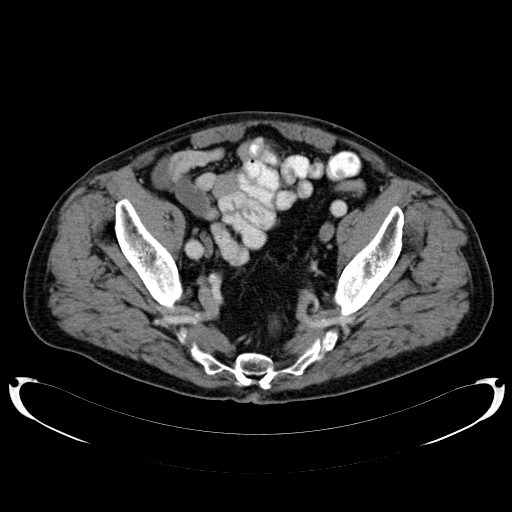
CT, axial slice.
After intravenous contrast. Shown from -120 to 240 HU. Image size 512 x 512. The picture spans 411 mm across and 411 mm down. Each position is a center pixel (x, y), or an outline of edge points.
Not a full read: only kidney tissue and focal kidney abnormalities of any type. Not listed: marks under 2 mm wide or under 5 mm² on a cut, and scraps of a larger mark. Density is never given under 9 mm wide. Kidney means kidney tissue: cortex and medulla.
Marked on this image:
No kidney is on this slice, which lies about 10 cm below the level of the kidneys.